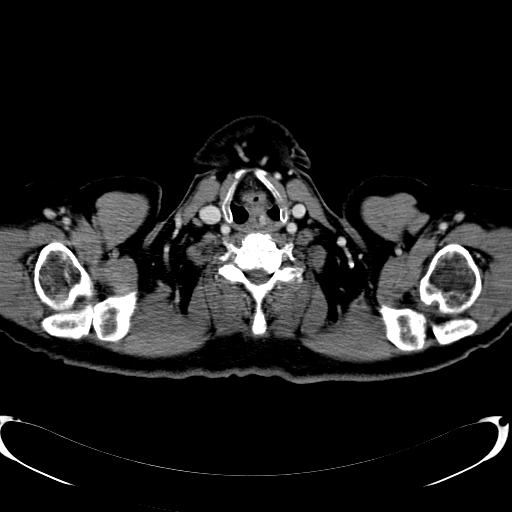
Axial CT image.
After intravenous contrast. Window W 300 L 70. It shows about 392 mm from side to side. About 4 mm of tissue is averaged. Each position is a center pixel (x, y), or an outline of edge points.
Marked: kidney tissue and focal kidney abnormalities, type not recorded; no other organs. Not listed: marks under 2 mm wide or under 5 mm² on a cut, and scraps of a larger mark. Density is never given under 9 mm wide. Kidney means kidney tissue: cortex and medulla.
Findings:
This slice is roughly 30 cm above the level of the kidneys and shows no kidney.